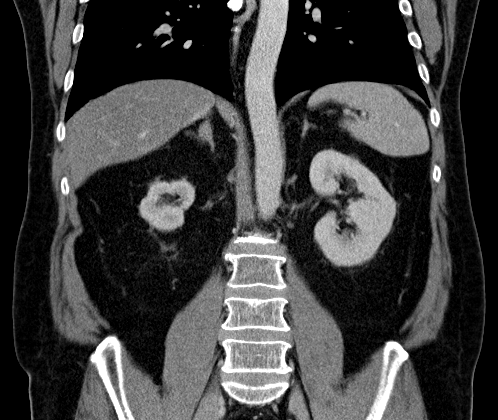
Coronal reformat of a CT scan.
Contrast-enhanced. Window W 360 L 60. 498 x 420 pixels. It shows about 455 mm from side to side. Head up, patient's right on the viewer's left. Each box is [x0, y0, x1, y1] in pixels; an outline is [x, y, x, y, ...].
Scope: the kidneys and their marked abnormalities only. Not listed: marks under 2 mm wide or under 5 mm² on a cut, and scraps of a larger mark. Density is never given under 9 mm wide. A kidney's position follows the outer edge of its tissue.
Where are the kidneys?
Right kidney [137, 178, 197, 233]. The left renal parenchyma is at [307, 147, 398, 268].
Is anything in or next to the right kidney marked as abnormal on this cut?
No. No focal abnormality is marked in the right kidney on this image.
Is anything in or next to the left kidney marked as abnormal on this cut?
No. No focal abnormality is marked in the left kidney on this image.